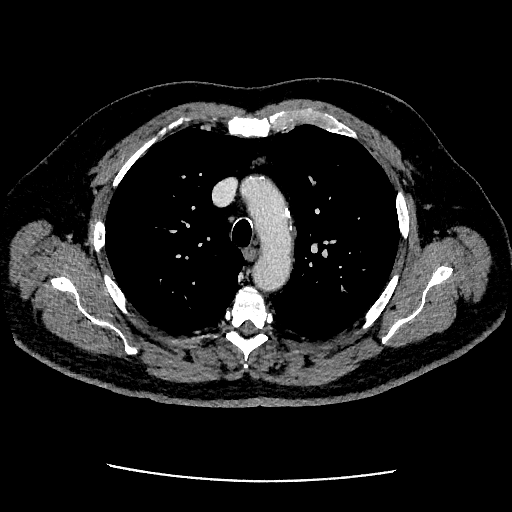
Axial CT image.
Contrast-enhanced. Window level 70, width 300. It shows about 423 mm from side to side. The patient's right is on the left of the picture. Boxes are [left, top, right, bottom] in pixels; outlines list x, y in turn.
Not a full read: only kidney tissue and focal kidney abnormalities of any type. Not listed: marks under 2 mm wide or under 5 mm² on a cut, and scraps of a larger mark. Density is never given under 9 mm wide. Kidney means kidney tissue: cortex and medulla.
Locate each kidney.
No kidney is on this slice, which lies roughly 20 cm above the level of the kidneys.
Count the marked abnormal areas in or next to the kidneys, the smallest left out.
None.